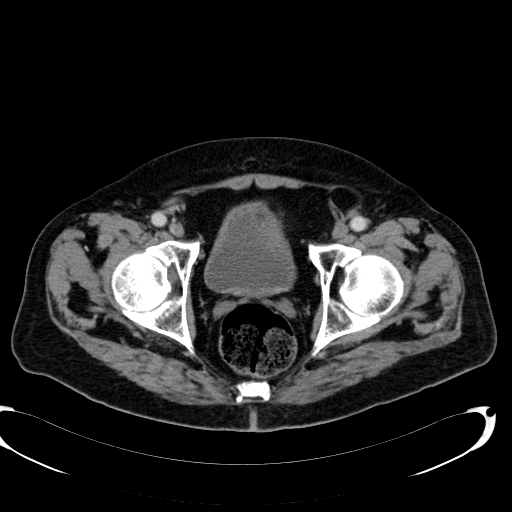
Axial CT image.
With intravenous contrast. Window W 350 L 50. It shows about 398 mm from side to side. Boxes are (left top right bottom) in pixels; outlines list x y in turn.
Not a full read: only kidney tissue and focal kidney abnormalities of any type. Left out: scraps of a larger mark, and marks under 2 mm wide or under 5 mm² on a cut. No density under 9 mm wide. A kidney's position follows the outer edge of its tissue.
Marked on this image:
This slice is about 18 cm below the level of the kidneys and shows no kidney.